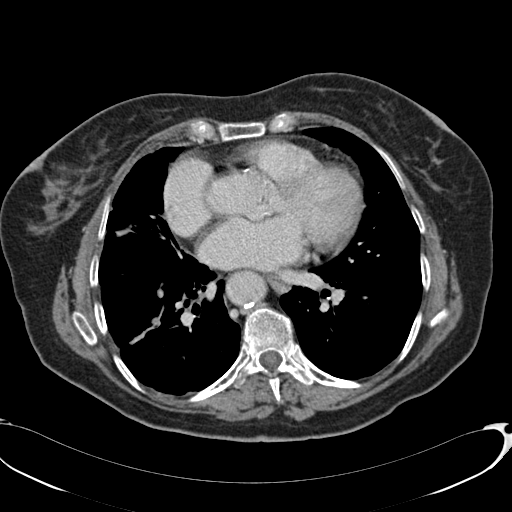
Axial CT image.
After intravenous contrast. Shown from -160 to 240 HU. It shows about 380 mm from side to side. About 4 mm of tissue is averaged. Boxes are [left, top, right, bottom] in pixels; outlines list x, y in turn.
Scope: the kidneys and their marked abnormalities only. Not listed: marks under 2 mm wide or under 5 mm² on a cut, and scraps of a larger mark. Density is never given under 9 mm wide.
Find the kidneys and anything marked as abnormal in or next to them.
The slice lies above the level of the kidneys, by about 11 cm; no kidney tissue is cut.